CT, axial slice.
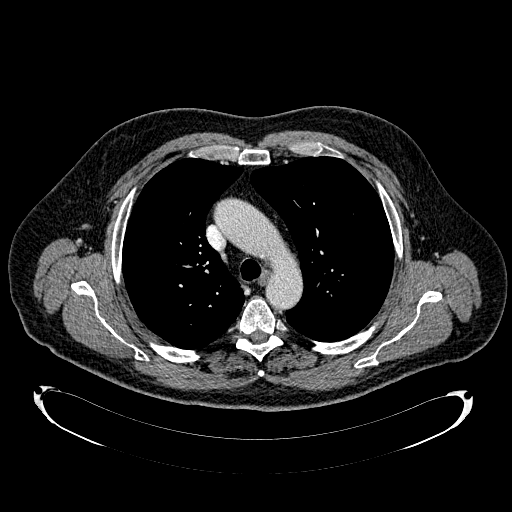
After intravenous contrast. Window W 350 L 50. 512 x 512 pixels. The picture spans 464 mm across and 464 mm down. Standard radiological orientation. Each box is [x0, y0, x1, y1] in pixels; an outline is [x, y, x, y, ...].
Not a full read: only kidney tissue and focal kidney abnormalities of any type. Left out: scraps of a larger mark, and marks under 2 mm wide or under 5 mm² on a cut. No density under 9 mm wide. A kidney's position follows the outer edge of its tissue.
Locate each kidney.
The slice lies above the level of the kidneys, by roughly 20 cm; no kidney tissue is cut.
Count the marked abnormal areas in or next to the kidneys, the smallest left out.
None.